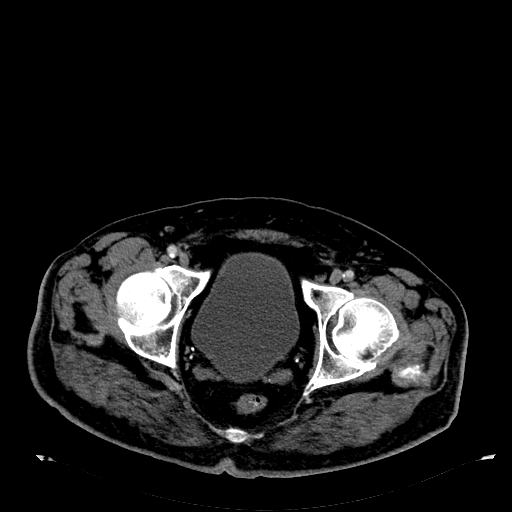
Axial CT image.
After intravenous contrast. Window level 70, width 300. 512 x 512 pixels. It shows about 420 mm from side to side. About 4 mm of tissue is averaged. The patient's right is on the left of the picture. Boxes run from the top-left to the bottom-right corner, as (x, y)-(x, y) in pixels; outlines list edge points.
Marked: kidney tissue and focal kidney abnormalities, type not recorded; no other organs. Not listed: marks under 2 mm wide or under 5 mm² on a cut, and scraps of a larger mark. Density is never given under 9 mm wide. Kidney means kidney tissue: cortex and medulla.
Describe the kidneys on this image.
No kidney is on this slice, which lies roughly 18 cm below the level of the kidneys.